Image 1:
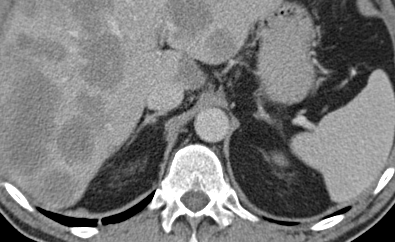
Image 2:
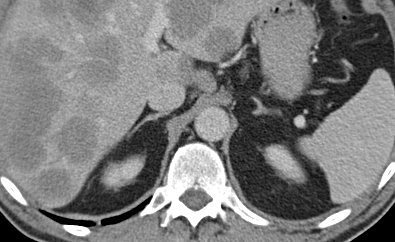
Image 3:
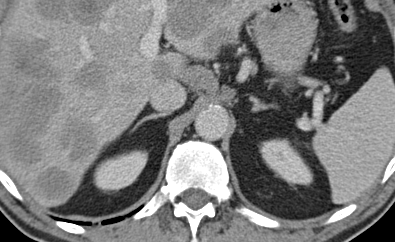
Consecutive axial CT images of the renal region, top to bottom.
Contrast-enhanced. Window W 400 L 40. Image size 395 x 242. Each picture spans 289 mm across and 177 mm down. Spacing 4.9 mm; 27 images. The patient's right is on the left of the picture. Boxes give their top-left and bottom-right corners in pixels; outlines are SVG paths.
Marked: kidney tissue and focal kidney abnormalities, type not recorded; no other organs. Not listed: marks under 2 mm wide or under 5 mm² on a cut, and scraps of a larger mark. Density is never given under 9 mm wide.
The left kidney comes into view on image 2. Right kidney: first seen on image 2. On image 2, right kidney x1=100 y1=154 x2=145 y2=188 and left kidney x1=263 y1=143 x2=305 y2=183. Images 1 to 3: no focal abnormality recorded.
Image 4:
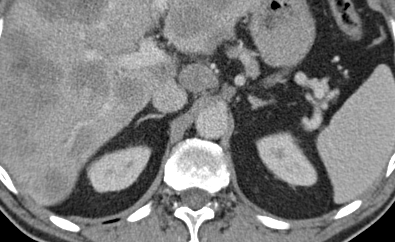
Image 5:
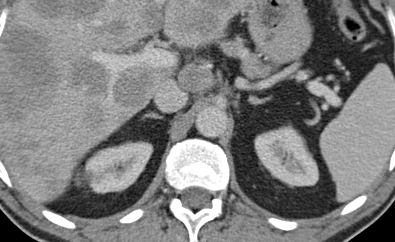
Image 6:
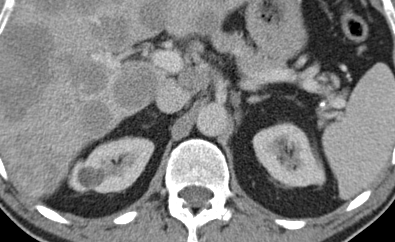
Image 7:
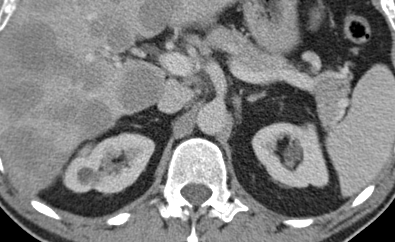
On image 4, right kidney x1=86 y1=143 x2=152 y2=194 and left kidney x1=255 y1=131 x2=319 y2=188. A marked area on the right continues beyond image 7.
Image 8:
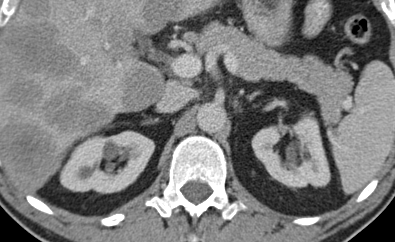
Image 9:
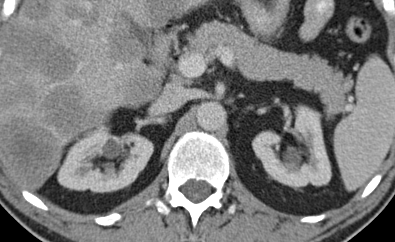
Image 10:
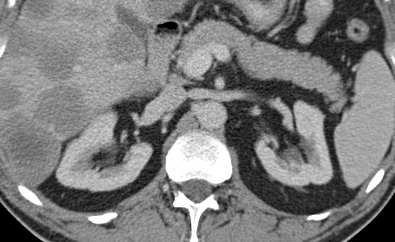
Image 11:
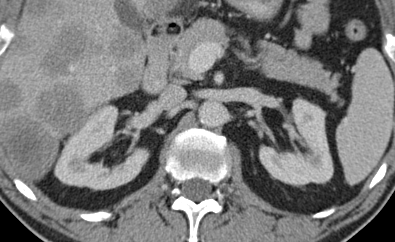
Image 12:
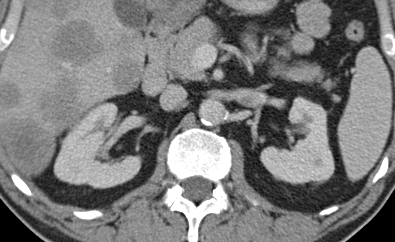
On image 9, right kidney outline M101 126H107L109 128V132L111 136L102 148V154L104 155L102 158H95L92 160V164L96 168H98L100 171H102L105 168H114L118 173L120 172V169L123 166L127 158V162H128L129 149L122 143L118 144L113 137H124L128 134H138L139 136H142L145 139L149 140L153 144V154L147 161L146 166L143 168V170L140 171L138 177L131 184L116 191L92 192L91 189L82 191L72 190V188L65 187L58 180V174L60 172L62 165L64 164L66 156L68 155L73 145L78 143L88 134L94 132Z and left kidney x1=250 y1=105 x2=333 y2=190. Focal abnormality of the right kidney, posterolateral upper pole, 21 by 17 mm, on images 5 to 9, widest on image 6 at x1=77 y1=166 x2=107 y2=188; average density 15 HU, hypodense to the adjacent parenchyma (110 HU). The right kidney has a focal abnormality of 18 by 15 mm, anteromedial part, at the junction of the interpolar region and upper pole, on images 8 to 10, widest on image 9 at x1=101 y1=136 x2=127 y2=159; average density 15 HU, close to water in density.
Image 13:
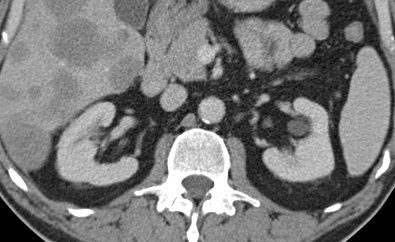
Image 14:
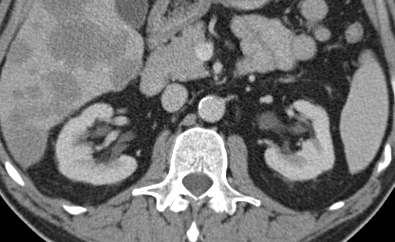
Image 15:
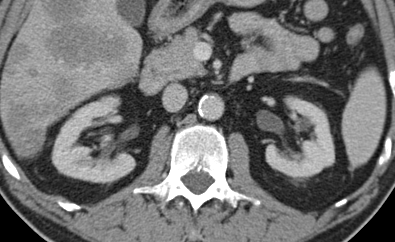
On image 13, right kidney x1=56 y1=101 x2=140 y2=187 and left kidney outline M298 98H305L310 100L311 102L320 104L327 111L329 119V139L331 140L335 166L333 167L332 173L329 174L327 177L318 178L317 180L313 181L284 180L283 178L273 173L265 165L264 162V152L268 148H277L280 151L291 152L292 154H293L298 144L310 135L311 127L309 119L304 115L296 113L294 110L293 103L295 99Z. Area marked in the left renal sinus, seen on image 13, x1=289 y1=117 x2=305 y2=133; as with every area marked in the sinus, lesion and collecting system are not told apart; attenuation near 5 HU, near water density, darker than the nearby kidney tissue (about 85 HU). Area marked in the left renal sinus, on image 15 at x1=296 y1=118 x2=309 y2=130.
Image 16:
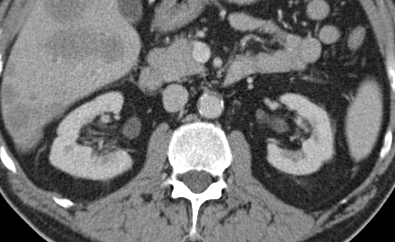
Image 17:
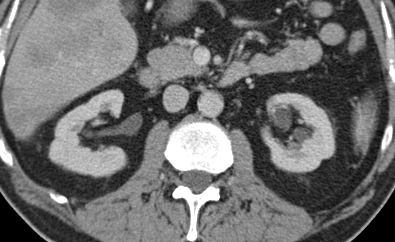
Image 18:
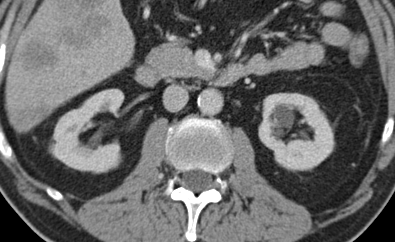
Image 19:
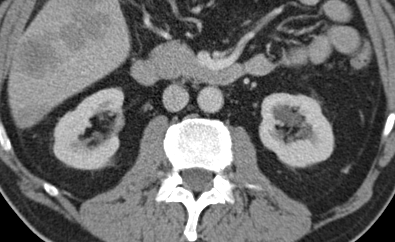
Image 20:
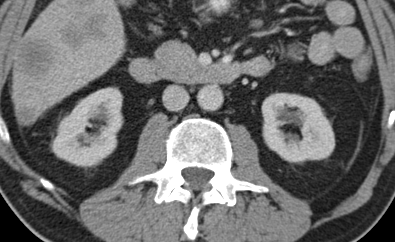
Image 19: left kidney x1=257 y1=91 x2=336 y2=169. Area marked in the left renal sinus, on images 17 to 18, widest on image 17 at x1=292 y1=127 x2=311 y2=141. Marked area at the sinus of the left kidney, seen from image 17 to 19; on image 17 it is at x1=274 y1=107 x2=292 y2=127; about 0 HU inside, close to water in density, darker than the nearby kidney tissue (about 90 HU).
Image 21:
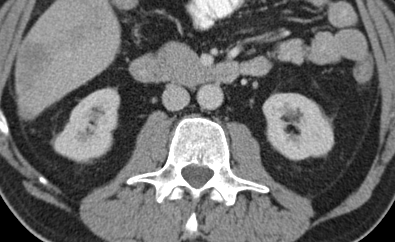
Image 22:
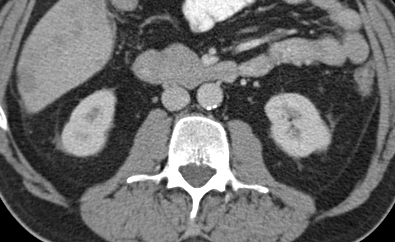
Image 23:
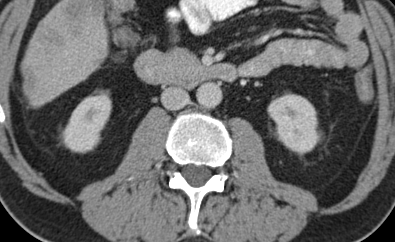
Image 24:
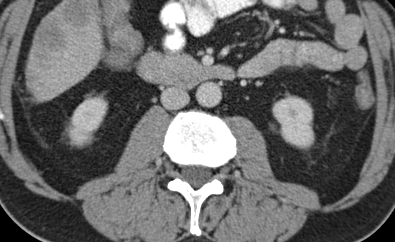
Image 21: right kidney x1=53 y1=86 x2=122 y2=164 and left kidney x1=262 y1=91 x2=336 y2=162. Images 21 to 24: no focal abnormality recorded.
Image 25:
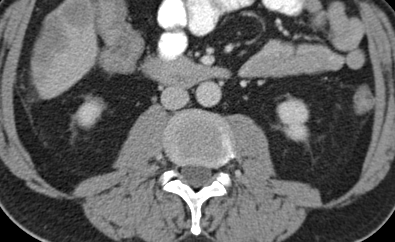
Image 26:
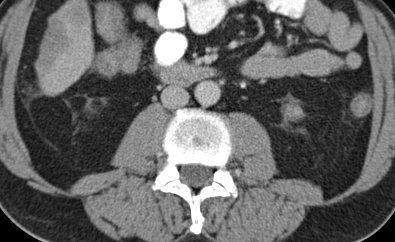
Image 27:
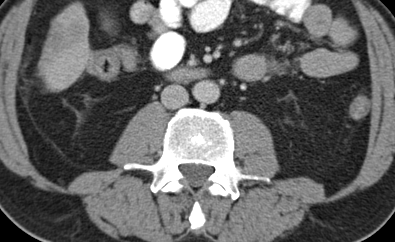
No focal abnormality is marked on images 25 to 27. Right kidney: last seen on image 25. The left kidney ends on image 26.
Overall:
Right kidney: about 13.5 cm long, about 170 mL of kidney tissue, two marked areas.
Left kidney: about 13 cm long, about 170 mL of kidney tissue, four marked areas.